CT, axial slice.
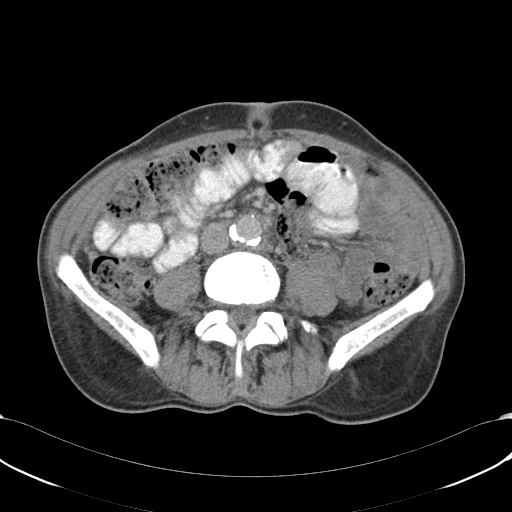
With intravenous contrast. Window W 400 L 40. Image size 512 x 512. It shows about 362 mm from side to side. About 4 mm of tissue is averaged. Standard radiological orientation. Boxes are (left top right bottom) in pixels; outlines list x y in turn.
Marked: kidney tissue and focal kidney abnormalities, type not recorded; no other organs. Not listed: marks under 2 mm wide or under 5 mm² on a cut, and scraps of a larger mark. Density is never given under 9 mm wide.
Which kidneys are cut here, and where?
The slice lies below the level of the kidneys, by less than 3 cm; no kidney tissue is cut.
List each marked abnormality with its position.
None.